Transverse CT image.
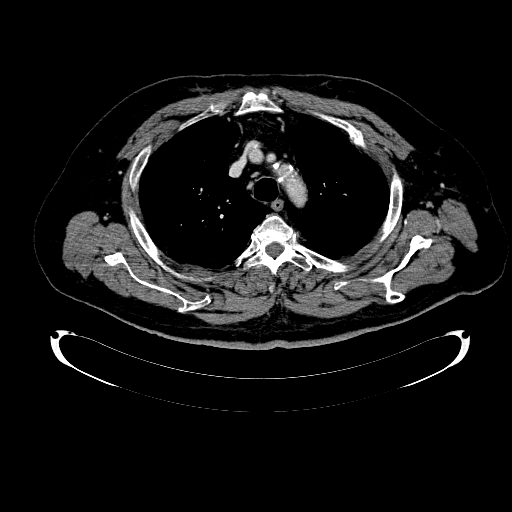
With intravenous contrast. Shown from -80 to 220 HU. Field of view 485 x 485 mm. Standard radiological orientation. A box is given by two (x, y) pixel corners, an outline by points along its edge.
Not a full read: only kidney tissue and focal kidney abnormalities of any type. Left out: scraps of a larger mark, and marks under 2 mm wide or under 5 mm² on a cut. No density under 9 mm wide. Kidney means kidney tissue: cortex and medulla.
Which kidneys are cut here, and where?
The slice lies above the level of the kidneys, by roughly 21 cm; no kidney tissue is cut.
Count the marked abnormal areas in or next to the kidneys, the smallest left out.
None.